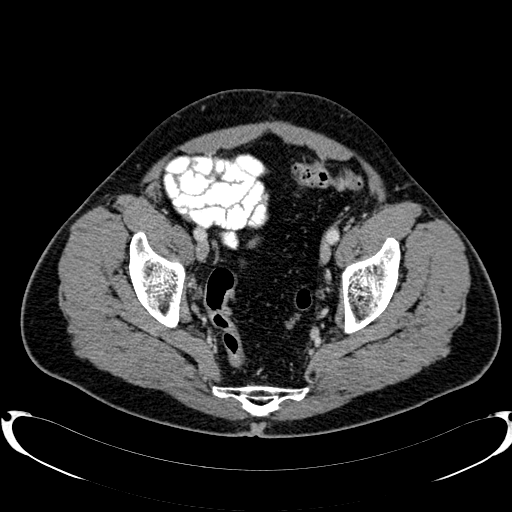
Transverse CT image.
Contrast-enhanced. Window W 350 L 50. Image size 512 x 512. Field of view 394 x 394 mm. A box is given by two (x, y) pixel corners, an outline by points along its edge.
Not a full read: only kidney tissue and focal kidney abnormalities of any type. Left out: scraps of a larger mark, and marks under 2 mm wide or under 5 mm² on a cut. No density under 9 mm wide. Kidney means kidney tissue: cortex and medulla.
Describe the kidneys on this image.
No kidney is on this slice, which lies about 13 cm below the level of the kidneys.